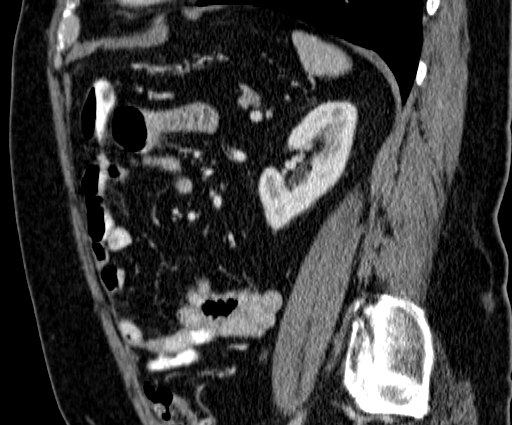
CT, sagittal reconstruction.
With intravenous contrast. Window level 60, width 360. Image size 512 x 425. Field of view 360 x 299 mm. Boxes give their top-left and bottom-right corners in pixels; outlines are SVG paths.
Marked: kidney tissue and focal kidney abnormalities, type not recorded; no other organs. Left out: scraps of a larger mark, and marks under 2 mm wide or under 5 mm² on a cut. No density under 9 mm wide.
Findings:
Left kidney tissue: outline M330 100H347L353 103L357 111V121L355 126L354 137L350 149V154L345 164L344 170L336 183L327 192L316 200L308 209L284 226L280 228H274L267 221L266 214L259 196L258 188L260 177L263 172L268 167L272 166L283 176L284 182L289 190L294 188L307 177L313 165L314 156L323 147L325 142L322 138H319L313 143L311 149H292L289 147V137L293 129L301 122V120L310 111L322 102H327Z.
No focal abnormality is marked in the left kidney on this image.